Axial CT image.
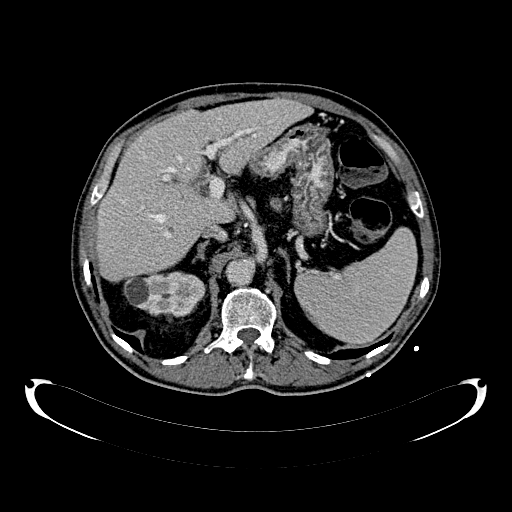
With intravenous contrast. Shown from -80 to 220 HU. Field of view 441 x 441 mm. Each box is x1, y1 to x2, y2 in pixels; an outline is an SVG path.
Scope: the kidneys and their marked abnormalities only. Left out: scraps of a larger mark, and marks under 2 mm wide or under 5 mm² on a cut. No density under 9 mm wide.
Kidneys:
Right kidney tissue: outline M175 271H184L196 276L200 279L205 287L204 299L197 310L191 311L189 316L179 319L174 317L170 313H165L160 316L153 317L132 307L127 301L125 294L129 296V299L137 305L145 303L150 296V285L143 277H147L150 274H163V277L165 278L168 276V272Z. No left kidney on this image.
24 mm focal abnormality of the right kidney, lateral part, outline M135 277L143 278L150 284L149 288L150 297L148 301L146 303H143L139 305L132 303L129 300V297L126 294V285Z; average density 5 HU, close to water in density, lower than the kidney tissue beside it (about 90 HU).
Focal abnormality of the right kidney, at x1=162 y1=272 x2=169 y2=279; smaller than 5 mm in this plane.
Focal abnormality of the right kidney, posterior part, 11 mm, at x1=163 y1=312 x2=175 y2=325.
Focal abnormality of the right kidney, at x1=177 y1=301 x2=183 y2=308; under 5 mm on this cut.